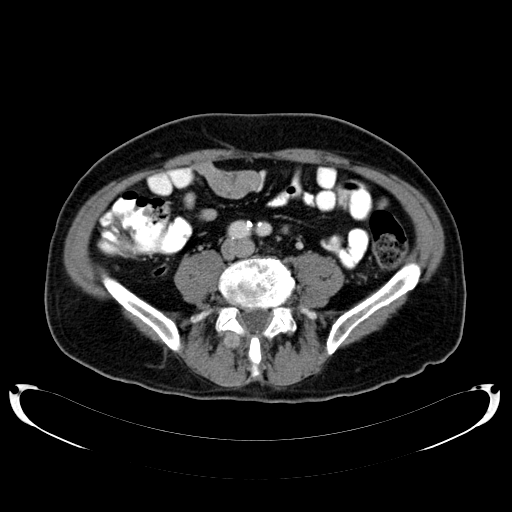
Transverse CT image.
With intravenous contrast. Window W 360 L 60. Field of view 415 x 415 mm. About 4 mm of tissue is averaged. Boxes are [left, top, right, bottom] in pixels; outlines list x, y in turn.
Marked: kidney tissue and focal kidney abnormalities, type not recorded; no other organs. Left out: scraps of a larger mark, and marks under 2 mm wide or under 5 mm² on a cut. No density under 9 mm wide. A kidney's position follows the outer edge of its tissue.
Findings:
No kidney is on this slice, which lies about 4 cm below the level of the kidneys.